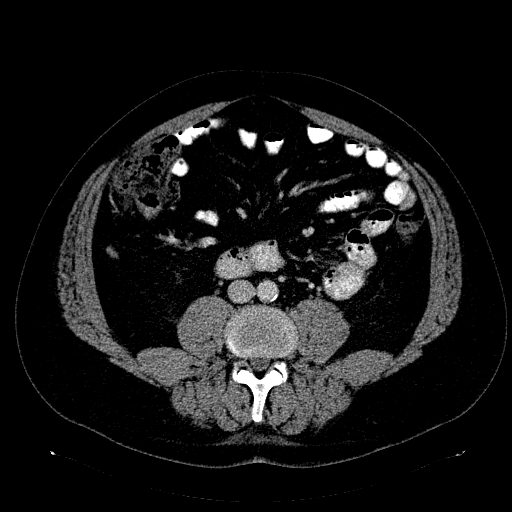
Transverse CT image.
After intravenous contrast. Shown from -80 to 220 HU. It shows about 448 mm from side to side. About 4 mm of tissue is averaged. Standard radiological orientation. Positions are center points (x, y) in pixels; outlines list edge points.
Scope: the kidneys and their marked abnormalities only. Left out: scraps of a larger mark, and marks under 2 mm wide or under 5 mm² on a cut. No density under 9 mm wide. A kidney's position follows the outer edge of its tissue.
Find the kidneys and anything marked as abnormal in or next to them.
This slice is less than 3 cm below the level of the kidneys and shows no kidney.